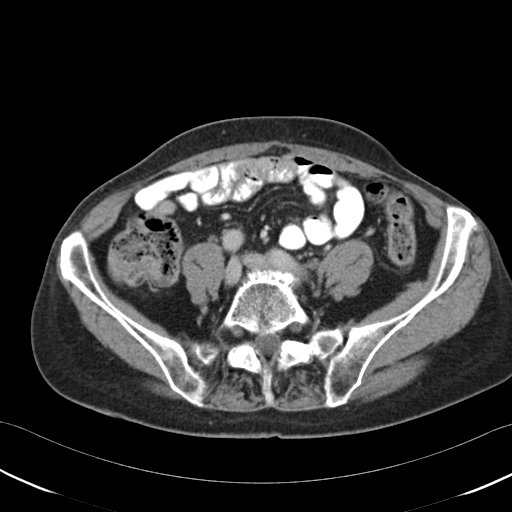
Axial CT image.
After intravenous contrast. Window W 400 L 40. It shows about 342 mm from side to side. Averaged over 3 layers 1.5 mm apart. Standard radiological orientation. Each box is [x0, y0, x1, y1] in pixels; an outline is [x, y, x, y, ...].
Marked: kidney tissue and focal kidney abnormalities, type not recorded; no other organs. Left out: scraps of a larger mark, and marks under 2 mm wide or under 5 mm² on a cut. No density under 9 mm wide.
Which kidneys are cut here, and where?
This slice is about 3 cm below the level of the kidneys and shows no kidney.
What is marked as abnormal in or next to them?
None.